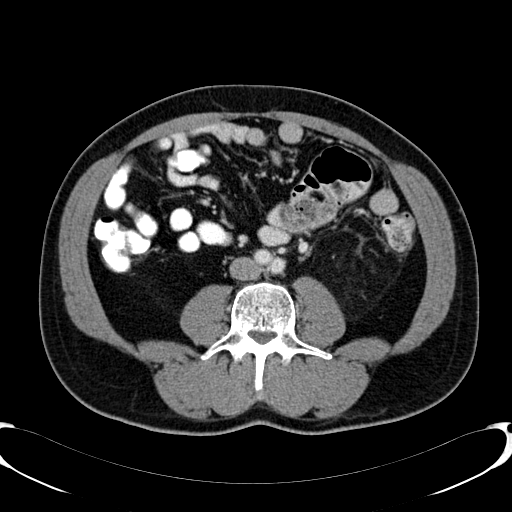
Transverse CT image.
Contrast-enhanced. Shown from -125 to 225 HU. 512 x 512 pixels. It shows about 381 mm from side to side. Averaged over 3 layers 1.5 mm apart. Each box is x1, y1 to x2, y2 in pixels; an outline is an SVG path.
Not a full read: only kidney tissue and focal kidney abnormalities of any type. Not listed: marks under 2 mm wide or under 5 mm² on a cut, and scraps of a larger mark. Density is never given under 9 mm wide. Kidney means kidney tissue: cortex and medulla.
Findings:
This slice is less than 3 cm below the level of the kidneys and shows no kidney.